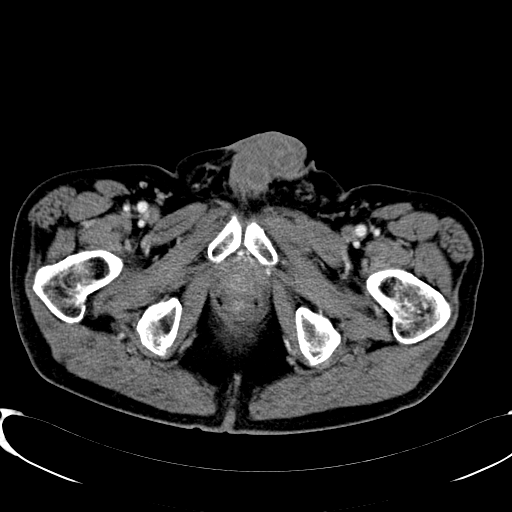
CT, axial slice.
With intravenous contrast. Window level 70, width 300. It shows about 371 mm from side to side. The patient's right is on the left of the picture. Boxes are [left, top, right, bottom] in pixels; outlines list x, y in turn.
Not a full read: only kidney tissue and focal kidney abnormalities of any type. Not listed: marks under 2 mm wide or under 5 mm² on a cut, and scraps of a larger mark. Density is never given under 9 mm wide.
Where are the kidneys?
This slice is about 21 cm below the level of the kidneys and shows no kidney.
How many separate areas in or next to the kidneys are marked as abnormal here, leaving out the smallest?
None.